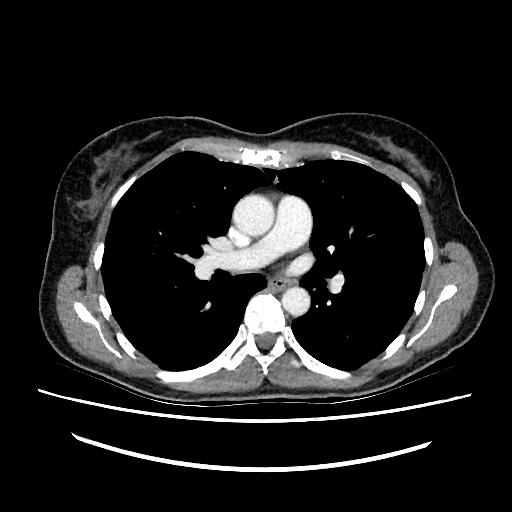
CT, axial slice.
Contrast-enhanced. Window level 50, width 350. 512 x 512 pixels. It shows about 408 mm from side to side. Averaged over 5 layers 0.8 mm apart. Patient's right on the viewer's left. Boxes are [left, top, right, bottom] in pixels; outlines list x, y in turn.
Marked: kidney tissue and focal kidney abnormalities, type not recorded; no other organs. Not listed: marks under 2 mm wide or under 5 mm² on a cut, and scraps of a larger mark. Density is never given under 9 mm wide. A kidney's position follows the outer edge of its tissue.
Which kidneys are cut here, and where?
This slice is about 14 cm above the level of the kidneys and shows no kidney.
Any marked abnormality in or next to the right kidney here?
No.
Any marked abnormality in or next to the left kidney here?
No.